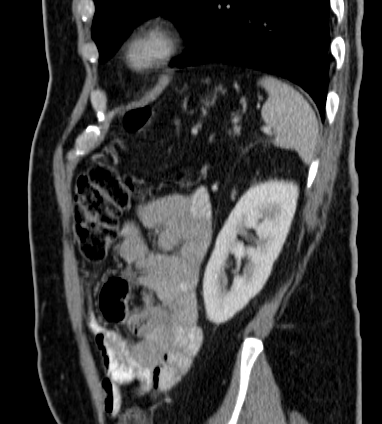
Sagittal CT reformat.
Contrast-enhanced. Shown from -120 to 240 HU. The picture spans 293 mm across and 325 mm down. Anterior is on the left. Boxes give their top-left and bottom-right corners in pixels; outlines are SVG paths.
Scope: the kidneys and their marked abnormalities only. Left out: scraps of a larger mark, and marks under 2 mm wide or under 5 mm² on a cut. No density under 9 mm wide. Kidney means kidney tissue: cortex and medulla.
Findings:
Left kidney x1=201 y1=178 x2=301 y2=327.
The left kidney shows no marked focal abnormality here.